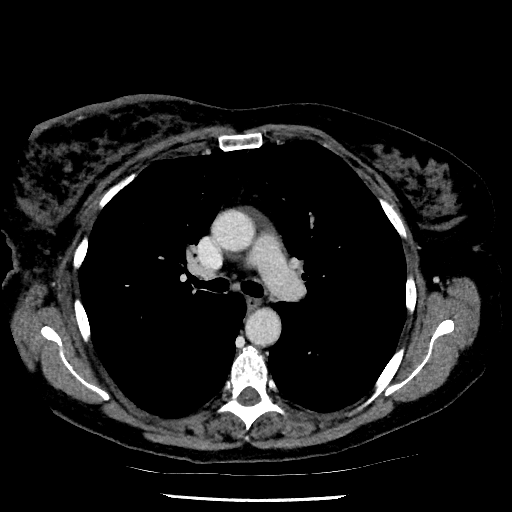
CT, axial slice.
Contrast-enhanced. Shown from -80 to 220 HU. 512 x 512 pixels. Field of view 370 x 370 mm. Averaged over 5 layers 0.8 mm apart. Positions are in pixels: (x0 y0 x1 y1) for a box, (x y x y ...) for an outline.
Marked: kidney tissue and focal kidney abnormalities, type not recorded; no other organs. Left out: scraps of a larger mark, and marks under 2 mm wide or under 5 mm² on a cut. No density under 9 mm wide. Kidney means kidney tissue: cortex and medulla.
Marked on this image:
The slice lies above the level of the kidneys, by about 17 cm; no kidney tissue is cut.